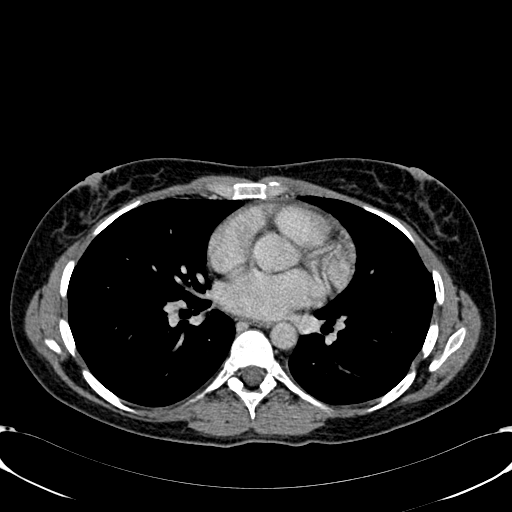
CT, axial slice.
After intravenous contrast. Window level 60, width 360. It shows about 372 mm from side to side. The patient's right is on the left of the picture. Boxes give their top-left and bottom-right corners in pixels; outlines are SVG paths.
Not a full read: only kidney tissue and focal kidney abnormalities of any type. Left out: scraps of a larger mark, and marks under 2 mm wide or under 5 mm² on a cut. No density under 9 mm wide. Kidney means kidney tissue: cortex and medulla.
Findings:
No kidney is on this slice, which lies about 9 cm above the level of the kidneys.